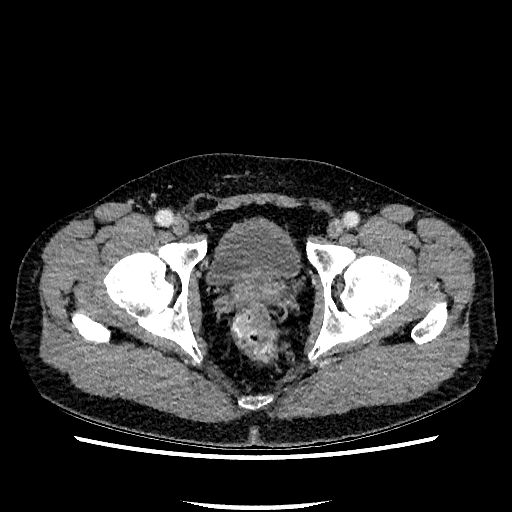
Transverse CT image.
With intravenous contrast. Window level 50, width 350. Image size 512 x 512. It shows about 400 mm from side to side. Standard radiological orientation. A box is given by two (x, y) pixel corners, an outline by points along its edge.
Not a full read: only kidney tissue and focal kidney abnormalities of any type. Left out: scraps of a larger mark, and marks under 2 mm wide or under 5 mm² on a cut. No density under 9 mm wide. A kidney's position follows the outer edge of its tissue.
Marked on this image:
The slice lies below the level of the kidneys, by roughly 19 cm; no kidney tissue is cut.